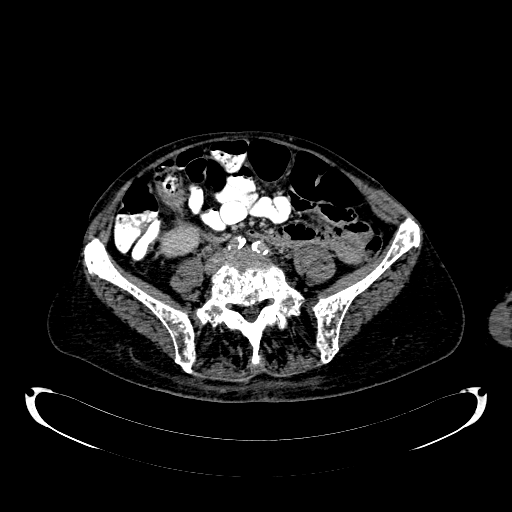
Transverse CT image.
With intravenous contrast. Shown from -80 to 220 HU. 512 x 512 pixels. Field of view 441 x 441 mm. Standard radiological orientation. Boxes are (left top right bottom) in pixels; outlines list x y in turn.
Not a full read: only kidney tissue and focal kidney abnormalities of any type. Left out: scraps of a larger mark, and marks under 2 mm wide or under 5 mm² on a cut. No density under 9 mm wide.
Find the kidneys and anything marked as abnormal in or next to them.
The right renal parenchyma is at (159 225 201 260). The left kidney is not seen on this cut.
The right kidney shows no marked lesion here.